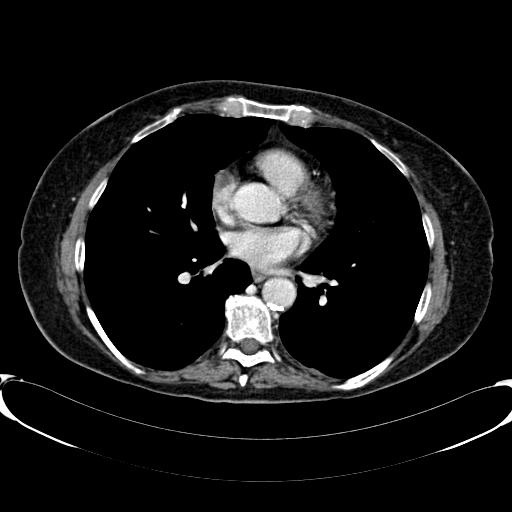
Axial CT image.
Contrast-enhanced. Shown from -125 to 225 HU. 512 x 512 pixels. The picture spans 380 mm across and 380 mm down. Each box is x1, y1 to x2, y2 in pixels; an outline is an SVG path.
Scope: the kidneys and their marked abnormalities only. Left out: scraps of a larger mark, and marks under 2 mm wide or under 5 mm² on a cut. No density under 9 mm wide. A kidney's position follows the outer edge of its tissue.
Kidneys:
This slice is about 15 cm above the level of the kidney and shows no kidney.